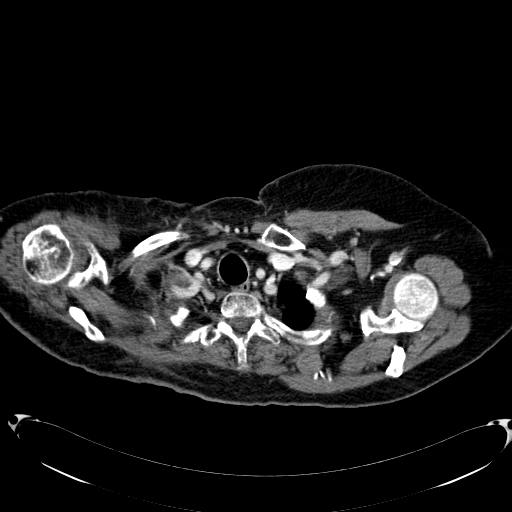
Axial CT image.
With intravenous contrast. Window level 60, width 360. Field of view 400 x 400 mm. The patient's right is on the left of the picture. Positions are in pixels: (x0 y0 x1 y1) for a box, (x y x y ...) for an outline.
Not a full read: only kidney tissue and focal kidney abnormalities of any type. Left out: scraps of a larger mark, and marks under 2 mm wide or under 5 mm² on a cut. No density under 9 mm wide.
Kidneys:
This slice is roughly 24 cm above the level of the kidneys and shows no kidney.